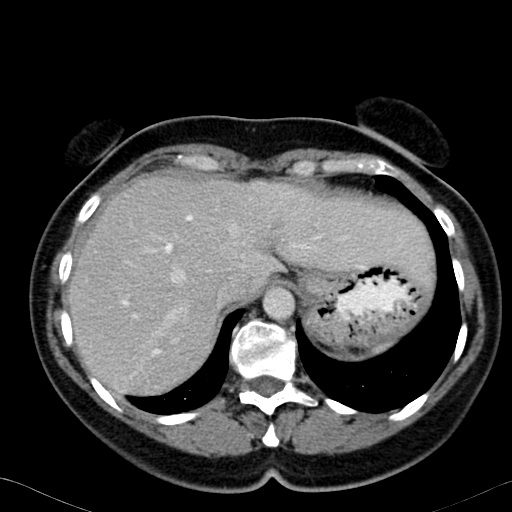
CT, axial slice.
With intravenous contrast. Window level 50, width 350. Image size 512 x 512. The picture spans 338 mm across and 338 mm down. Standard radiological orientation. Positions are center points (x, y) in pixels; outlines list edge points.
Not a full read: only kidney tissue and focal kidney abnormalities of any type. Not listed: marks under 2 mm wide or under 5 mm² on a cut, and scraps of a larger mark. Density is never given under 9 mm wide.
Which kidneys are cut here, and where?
The slice lies above the level of the kidneys, by less than 3 cm; no kidney tissue is cut.
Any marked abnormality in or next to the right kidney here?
No.
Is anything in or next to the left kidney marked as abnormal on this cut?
No.